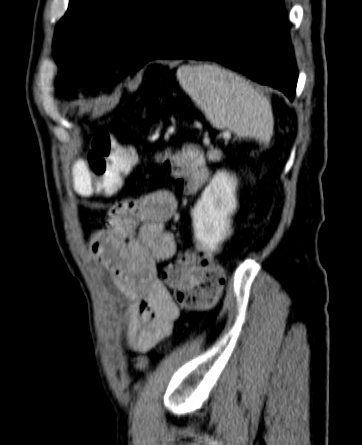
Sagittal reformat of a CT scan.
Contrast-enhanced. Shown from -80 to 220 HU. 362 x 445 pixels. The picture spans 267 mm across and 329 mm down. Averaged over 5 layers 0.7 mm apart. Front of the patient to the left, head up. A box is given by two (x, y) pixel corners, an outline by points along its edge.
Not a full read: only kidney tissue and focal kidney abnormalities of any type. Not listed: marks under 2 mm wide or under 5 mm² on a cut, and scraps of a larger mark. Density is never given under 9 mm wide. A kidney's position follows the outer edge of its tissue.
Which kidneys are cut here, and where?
Left kidney tissue: (190, 169)-(239, 255).
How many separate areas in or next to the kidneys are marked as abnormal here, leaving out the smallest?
None.
The left kidney shows no marked focal abnormality here.